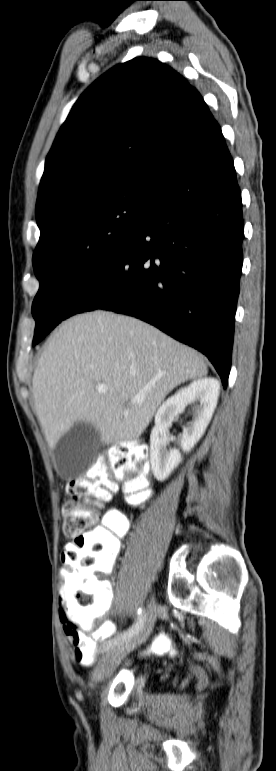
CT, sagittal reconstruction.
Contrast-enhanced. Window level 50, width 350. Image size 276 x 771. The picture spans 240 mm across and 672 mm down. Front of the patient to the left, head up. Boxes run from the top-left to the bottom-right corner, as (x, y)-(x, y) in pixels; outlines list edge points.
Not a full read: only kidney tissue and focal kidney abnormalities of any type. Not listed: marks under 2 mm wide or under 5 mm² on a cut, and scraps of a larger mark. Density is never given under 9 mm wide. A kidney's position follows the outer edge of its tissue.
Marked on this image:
Right kidney tissue: (148, 375)-(222, 484).
No focal lesion is recorded in the right kidney on this cut.